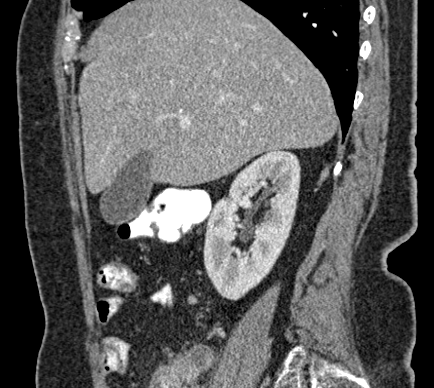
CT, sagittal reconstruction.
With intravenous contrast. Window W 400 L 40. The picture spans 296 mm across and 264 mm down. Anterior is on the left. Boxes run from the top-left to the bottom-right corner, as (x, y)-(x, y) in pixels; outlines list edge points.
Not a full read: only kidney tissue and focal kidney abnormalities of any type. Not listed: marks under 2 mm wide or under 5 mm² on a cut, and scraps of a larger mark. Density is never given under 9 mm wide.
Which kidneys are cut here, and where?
Right kidney tissue: (202, 150)-(303, 303).
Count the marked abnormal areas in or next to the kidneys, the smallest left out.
None.
The right kidney shows no marked lesion here.